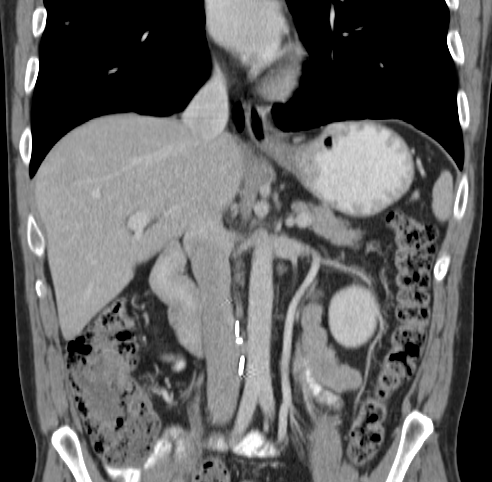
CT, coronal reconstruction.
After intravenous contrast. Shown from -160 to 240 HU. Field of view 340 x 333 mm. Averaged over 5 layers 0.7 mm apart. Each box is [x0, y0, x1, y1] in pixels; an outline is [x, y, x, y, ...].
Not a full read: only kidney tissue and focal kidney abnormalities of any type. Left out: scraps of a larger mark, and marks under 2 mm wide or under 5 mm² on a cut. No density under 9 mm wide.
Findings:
No right kidney on this image. Left kidney tissue: outline [350, 286, 359, 286, 367, 289, 376, 300, 379, 311, 378, 320, 375, 324, 371, 336, 365, 342, 356, 346, 346, 346, 336, 340, 332, 334, 332, 325, 330, 323, 329, 314, 330, 306, 336, 293].
The left kidney shows no marked focal lesion here.